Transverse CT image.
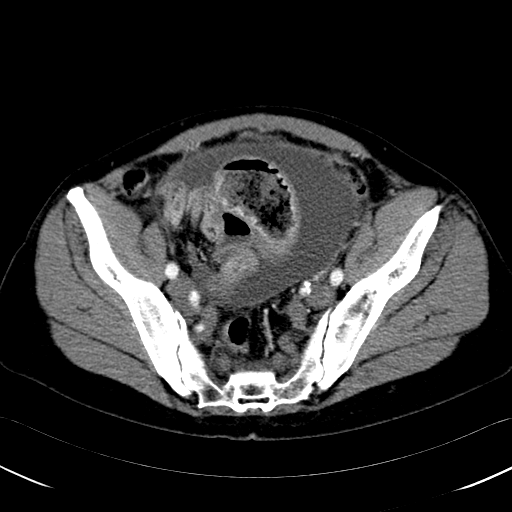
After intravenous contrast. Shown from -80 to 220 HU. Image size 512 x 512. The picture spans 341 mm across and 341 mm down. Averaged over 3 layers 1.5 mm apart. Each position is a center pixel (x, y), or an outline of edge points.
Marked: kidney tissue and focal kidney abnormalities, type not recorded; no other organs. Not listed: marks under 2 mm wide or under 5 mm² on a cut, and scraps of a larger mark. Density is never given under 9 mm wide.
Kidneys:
This slice is roughly 12 cm below the level of the kidneys and shows no kidney.